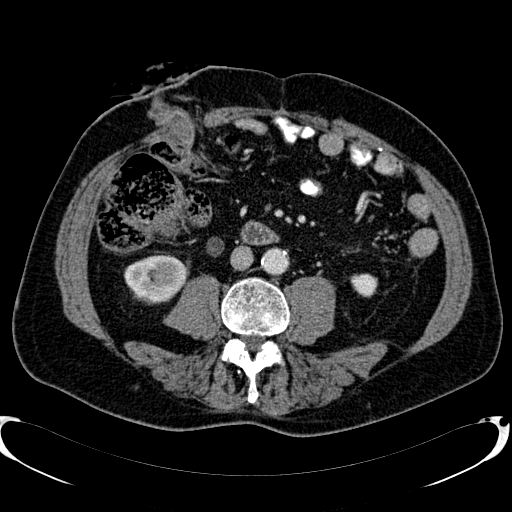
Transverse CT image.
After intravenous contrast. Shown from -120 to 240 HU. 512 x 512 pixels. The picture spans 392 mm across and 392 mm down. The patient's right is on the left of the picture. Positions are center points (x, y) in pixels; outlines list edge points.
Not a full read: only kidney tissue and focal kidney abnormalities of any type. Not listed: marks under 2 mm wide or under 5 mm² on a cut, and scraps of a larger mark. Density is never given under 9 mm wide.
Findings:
Right kidney tissue: outline (153, 256) (175, 257) (177, 260) (183, 263) (185, 272) (187, 273) (187, 276) (185, 277) (185, 282) (178, 293) (171, 299) (166, 300) (165, 302) (152, 303) (138, 299) (131, 288) (129, 287) (127, 281) (125, 280) (125, 270) (129, 265) (134, 264) (137, 261) (148, 259) (149, 257); the slice crosses its lower third. Left kidney tissue: outline (355, 274) (370, 274) (371, 276) (376, 278) (377, 287) (375, 293) (370, 296) (360, 295) (354, 289) (353, 284) (351, 283) (351, 277) (354, 276); the slice crosses its lower third.
No focal abnormality is marked in either kidney on this image.